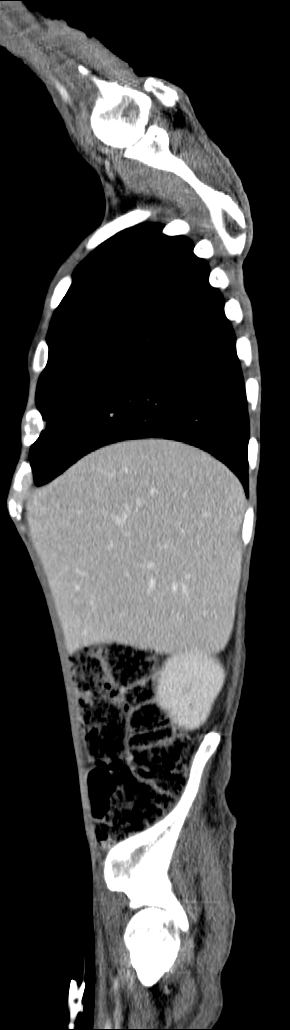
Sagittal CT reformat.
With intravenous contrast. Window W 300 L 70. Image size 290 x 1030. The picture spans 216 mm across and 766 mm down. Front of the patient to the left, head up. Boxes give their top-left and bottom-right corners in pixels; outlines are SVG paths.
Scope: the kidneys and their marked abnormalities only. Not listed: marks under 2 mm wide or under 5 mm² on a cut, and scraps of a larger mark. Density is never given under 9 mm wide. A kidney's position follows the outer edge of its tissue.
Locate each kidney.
Right kidney x1=157 y1=648 x2=226 y2=730.
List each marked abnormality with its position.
No focal abnormality is recorded in the right kidney on this cut.